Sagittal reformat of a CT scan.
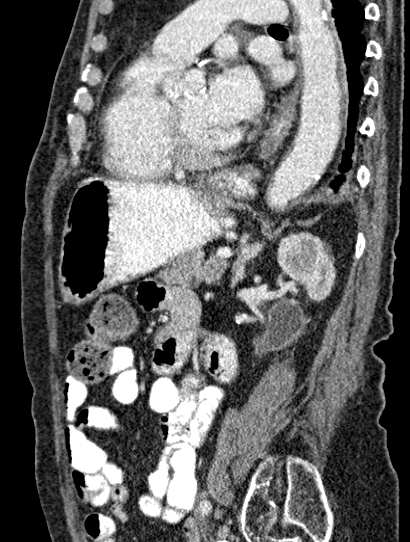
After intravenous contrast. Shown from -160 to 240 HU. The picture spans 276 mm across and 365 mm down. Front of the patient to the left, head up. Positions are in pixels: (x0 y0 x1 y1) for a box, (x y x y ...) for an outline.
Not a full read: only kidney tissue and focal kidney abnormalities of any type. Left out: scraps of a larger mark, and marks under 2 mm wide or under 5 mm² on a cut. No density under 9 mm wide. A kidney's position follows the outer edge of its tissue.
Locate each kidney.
The left renal parenchyma is at (276 230 337 303).
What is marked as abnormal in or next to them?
The left kidney shows no marked focal lesion here.